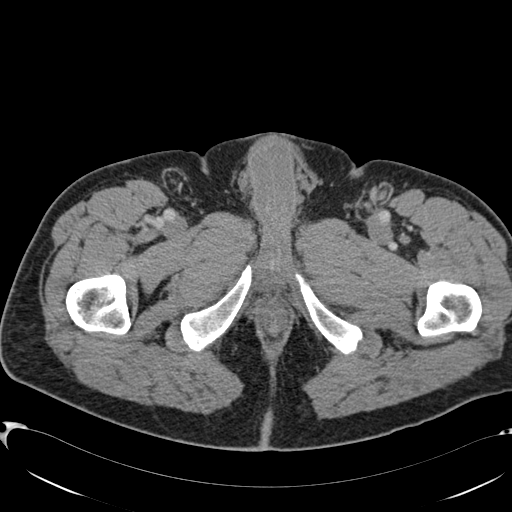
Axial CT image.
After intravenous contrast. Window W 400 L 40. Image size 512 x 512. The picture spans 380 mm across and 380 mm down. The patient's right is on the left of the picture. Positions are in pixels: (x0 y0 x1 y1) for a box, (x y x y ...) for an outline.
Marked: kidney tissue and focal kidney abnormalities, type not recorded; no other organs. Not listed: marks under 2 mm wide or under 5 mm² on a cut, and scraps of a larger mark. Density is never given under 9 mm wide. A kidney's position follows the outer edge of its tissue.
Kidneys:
This slice is about 24 cm below the level of the kidney and shows no kidney.